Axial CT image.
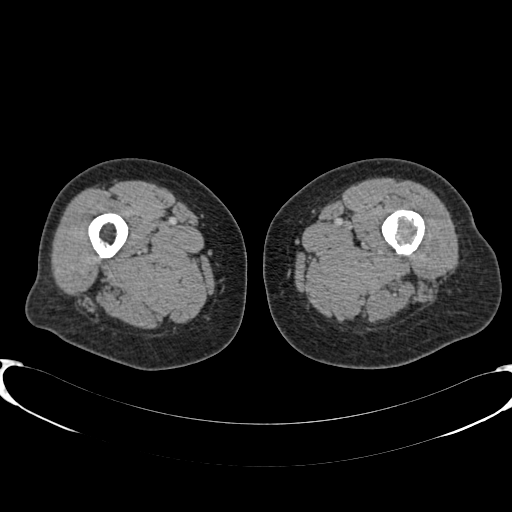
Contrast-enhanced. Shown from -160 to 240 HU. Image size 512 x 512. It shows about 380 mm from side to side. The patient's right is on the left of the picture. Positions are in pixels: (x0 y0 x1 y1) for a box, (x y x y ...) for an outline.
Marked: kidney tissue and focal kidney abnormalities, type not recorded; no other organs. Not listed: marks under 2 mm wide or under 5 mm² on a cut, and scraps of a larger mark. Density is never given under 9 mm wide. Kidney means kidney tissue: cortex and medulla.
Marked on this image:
No kidney is on this slice, which lies roughly 29 cm below the level of the kidneys.